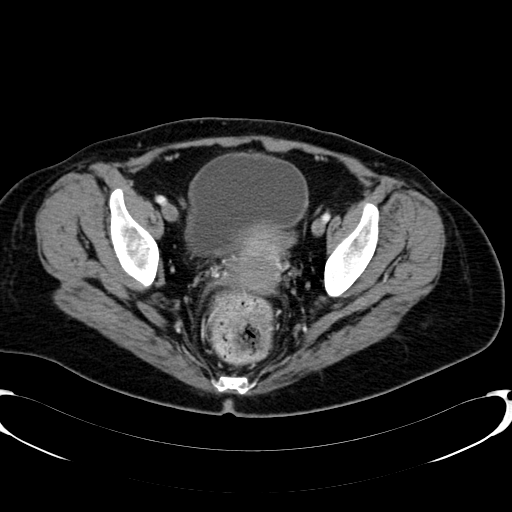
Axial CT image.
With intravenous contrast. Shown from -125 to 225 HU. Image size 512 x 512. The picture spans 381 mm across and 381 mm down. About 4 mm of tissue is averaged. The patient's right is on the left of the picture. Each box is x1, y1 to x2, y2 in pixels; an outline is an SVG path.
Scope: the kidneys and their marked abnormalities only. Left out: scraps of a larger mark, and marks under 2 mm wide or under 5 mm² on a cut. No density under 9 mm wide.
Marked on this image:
No kidney is on this slice, which lies roughly 12 cm below the level of the kidneys.